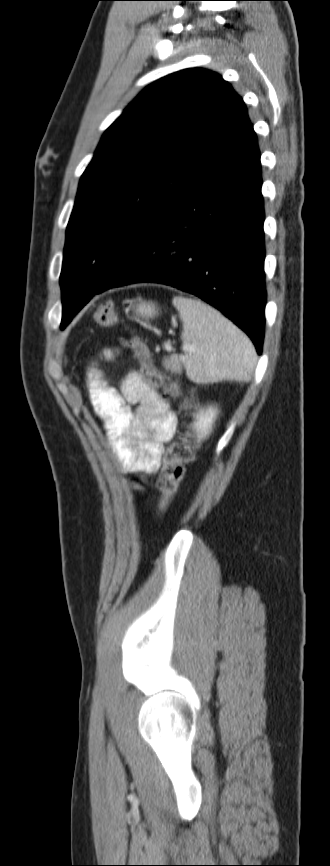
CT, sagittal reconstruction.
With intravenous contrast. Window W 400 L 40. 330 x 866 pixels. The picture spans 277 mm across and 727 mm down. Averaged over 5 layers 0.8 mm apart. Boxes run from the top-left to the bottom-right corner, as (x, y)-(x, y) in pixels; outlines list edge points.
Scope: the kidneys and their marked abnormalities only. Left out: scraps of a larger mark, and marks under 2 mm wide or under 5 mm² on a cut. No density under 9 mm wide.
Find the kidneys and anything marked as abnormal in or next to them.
Left kidney (194, 406)-(219, 438).
No focal abnormality is recorded in the left kidney on this cut.